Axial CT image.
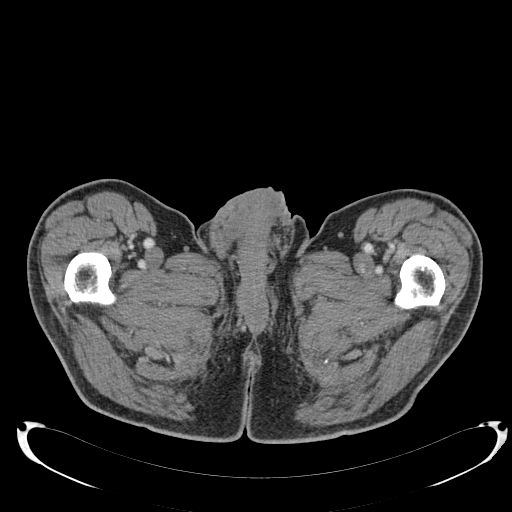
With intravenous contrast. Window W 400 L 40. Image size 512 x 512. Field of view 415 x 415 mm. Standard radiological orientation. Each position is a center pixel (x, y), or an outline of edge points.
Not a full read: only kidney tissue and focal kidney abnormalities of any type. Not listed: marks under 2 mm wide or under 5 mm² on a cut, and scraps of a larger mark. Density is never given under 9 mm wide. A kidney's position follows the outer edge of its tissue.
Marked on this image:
The slice lies below the level of the kidneys, by about 24 cm; no kidney tissue is cut.